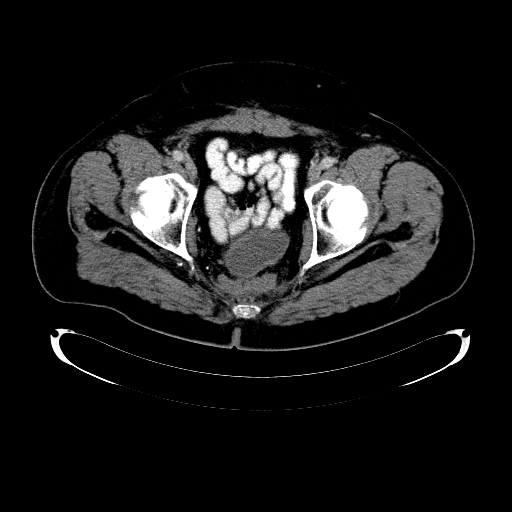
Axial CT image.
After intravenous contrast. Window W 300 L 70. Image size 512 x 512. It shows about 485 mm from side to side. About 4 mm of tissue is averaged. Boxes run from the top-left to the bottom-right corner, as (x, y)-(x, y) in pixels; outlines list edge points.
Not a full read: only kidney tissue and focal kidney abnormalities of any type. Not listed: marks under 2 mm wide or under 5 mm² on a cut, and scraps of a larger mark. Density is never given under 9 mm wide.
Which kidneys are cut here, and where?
The slice lies below the level of the kidneys, by roughly 14 cm; no kidney tissue is cut.
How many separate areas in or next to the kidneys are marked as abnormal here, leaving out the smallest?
None.